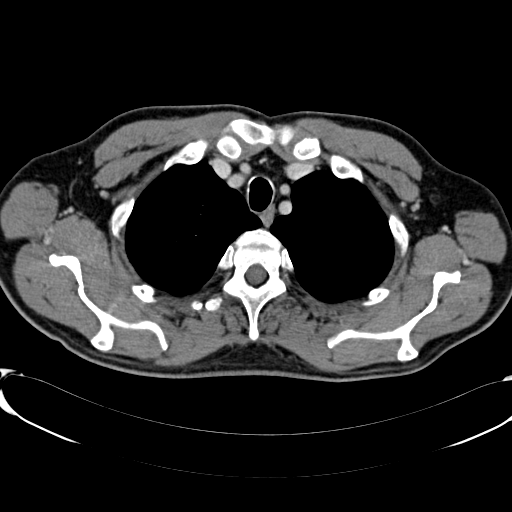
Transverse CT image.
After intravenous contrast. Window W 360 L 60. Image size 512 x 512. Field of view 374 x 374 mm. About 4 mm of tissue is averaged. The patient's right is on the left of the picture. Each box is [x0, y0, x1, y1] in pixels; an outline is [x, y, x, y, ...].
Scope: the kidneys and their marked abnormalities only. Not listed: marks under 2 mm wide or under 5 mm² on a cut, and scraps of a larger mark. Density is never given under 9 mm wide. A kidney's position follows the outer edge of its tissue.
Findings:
No kidney is on this slice, which lies about 23 cm above the level of the kidneys.